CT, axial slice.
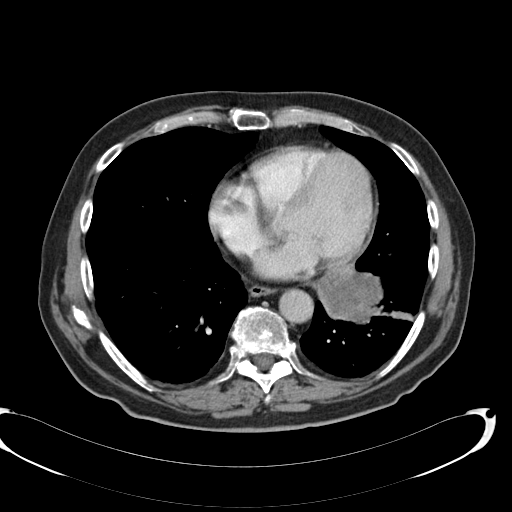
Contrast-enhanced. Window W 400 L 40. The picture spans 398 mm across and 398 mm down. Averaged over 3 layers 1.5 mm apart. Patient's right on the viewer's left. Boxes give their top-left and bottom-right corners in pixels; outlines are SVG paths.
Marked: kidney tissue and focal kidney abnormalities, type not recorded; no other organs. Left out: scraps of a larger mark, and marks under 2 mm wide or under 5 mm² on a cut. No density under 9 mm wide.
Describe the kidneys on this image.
No kidney is on this slice, which lies roughly 9 cm above the level of the kidneys.